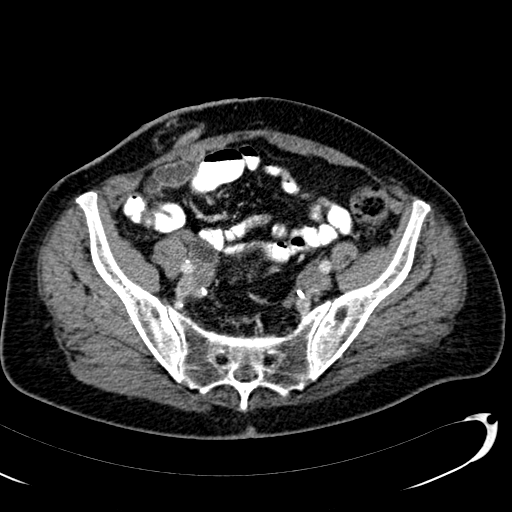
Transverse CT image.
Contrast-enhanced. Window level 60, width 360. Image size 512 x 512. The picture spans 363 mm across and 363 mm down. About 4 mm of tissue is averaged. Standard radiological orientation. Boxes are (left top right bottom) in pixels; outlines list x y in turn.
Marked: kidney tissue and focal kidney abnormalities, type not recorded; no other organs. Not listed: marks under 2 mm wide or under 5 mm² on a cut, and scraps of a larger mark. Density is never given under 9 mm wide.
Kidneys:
The slice lies below the level of the kidneys, by about 6 cm; no kidney tissue is cut.